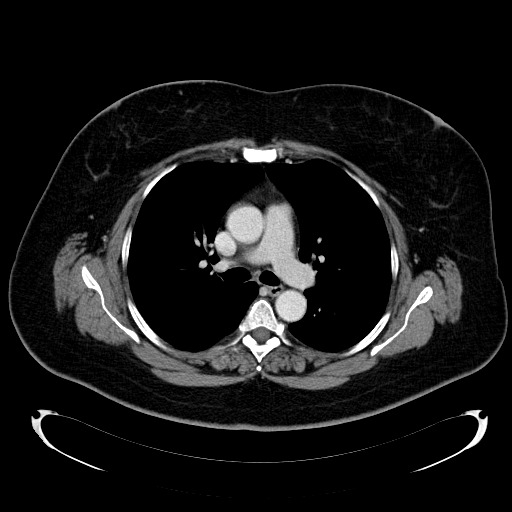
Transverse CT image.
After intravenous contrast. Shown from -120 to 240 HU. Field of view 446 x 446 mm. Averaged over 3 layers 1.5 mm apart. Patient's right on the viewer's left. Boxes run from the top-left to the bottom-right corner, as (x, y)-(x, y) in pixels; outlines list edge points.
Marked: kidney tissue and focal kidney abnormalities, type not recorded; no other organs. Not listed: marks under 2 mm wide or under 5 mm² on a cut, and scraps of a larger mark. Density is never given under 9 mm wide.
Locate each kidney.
This slice is about 17 cm above the level of the kidneys and shows no kidney.
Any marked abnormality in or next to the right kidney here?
No.
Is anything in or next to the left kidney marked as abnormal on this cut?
No.